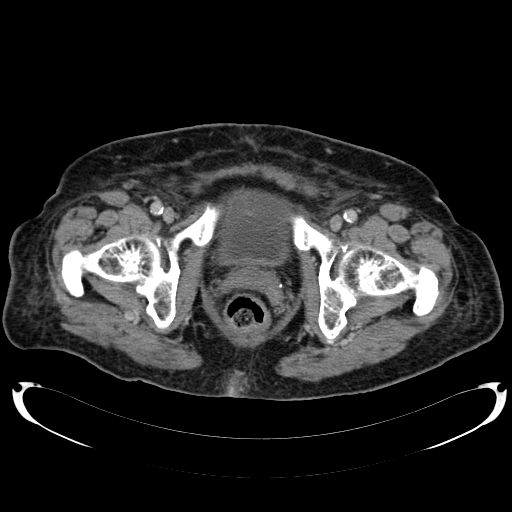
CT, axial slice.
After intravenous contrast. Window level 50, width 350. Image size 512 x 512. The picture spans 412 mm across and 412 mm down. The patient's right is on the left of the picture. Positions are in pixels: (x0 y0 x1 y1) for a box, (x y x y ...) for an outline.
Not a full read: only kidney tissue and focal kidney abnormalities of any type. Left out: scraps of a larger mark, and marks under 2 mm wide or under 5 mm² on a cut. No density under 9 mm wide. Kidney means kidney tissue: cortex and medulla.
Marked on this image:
The slice lies below the level of the kidneys, by roughly 17 cm; no kidney tissue is cut.